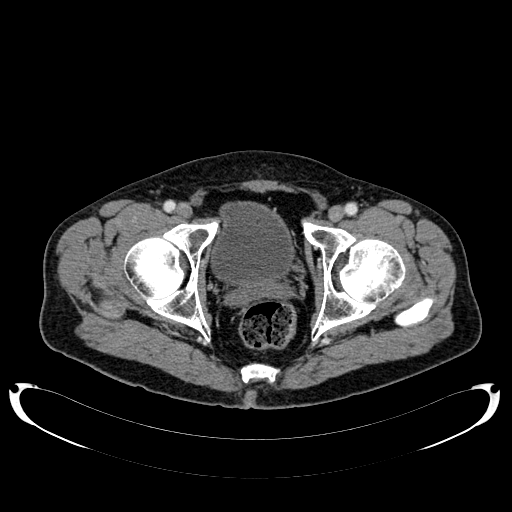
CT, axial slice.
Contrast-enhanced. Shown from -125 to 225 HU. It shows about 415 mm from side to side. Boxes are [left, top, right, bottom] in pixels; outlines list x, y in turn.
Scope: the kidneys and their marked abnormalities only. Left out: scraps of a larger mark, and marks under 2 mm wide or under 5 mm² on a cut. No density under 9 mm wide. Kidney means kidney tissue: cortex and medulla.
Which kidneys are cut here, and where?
No kidney is on this slice, which lies roughly 18 cm below the level of the kidneys.
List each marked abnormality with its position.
None.